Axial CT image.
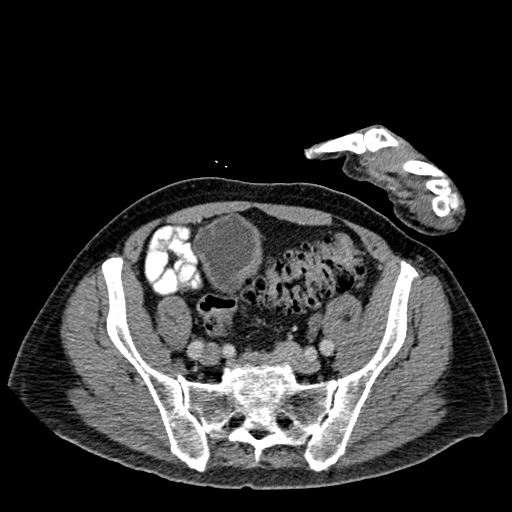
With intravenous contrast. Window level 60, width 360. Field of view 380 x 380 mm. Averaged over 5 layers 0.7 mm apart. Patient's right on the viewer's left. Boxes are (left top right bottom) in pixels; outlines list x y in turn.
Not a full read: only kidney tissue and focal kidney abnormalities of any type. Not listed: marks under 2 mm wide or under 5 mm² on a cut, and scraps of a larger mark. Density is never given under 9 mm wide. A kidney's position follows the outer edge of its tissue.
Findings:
The slice lies below the level of the kidney, by about 8 cm; no kidney tissue is cut.